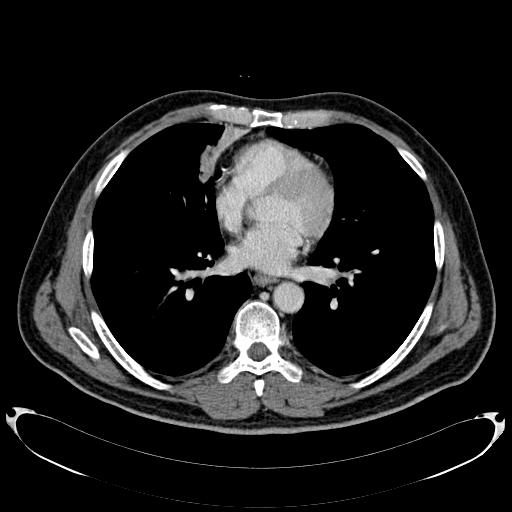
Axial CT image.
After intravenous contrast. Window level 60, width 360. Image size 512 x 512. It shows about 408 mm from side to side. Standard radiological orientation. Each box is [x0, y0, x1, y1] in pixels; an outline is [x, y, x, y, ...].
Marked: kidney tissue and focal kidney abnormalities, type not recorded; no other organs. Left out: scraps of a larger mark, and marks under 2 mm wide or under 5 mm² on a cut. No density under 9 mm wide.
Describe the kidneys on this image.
No kidney is on this slice, which lies roughly 14 cm above the level of the kidneys.